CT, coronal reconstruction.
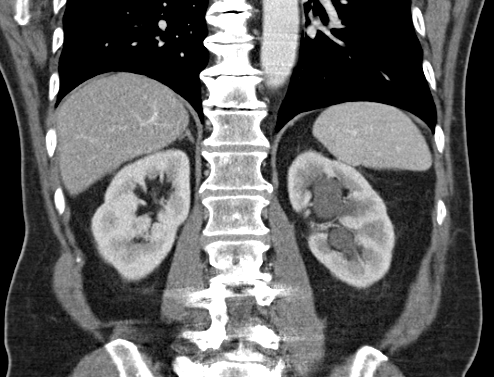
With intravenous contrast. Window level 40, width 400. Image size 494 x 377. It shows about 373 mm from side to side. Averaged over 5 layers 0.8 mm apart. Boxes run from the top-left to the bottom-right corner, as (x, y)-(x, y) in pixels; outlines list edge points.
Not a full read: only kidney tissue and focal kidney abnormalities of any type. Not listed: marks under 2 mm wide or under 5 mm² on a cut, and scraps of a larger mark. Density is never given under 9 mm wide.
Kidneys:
The right renal parenchyma is at (89, 148)-(192, 281). The left renal parenchyma is at (286, 149)-(397, 290).
No focal abnormality is marked in either kidney on this image.